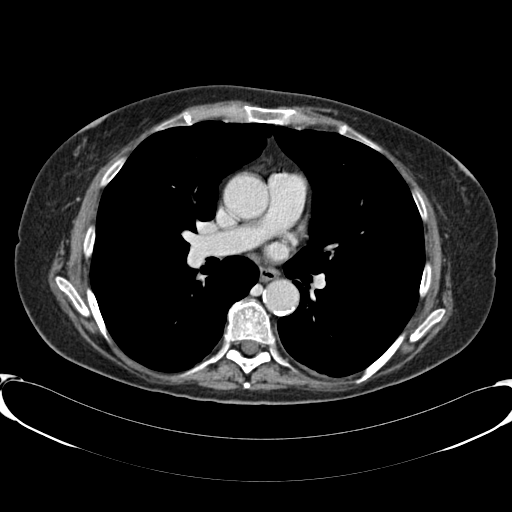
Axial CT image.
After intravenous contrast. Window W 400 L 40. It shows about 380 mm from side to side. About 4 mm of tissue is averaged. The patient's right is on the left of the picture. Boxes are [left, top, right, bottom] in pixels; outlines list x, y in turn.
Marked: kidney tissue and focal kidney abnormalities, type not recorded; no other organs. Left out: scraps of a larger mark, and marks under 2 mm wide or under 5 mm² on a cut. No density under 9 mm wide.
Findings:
This slice is about 17 cm above the level of the kidney and shows no kidney.